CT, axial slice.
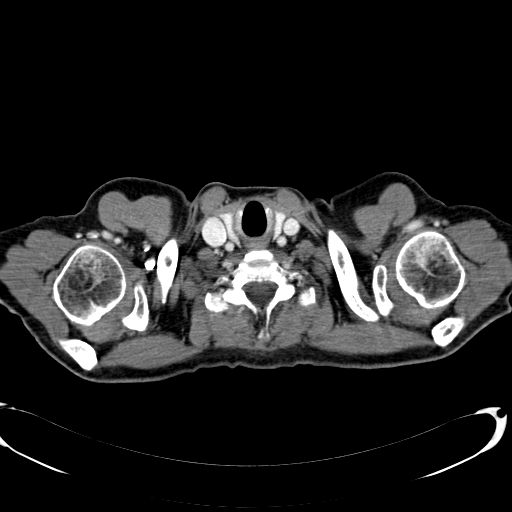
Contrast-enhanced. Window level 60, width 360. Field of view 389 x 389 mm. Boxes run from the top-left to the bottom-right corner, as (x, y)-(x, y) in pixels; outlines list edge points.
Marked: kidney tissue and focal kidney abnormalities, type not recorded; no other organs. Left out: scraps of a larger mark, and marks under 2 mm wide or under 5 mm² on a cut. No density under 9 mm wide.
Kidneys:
The slice lies above the level of the kidney, by about 29 cm; no kidney tissue is cut.